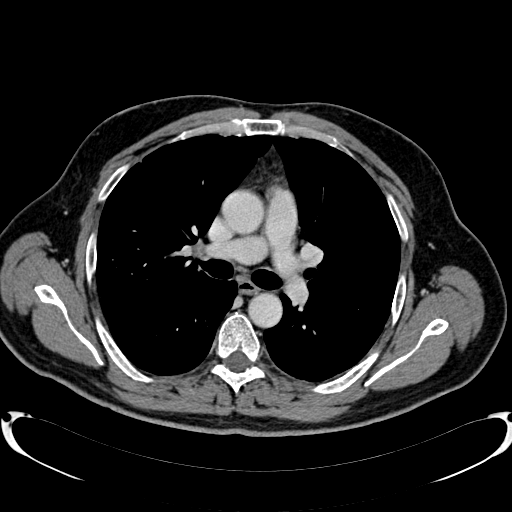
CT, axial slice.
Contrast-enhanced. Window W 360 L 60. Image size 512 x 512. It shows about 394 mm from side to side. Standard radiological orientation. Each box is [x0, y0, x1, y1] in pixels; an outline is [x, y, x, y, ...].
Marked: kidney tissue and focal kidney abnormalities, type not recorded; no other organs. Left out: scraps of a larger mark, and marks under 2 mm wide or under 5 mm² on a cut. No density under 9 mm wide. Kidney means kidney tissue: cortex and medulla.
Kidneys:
This slice is about 15 cm above the level of the kidneys and shows no kidney.